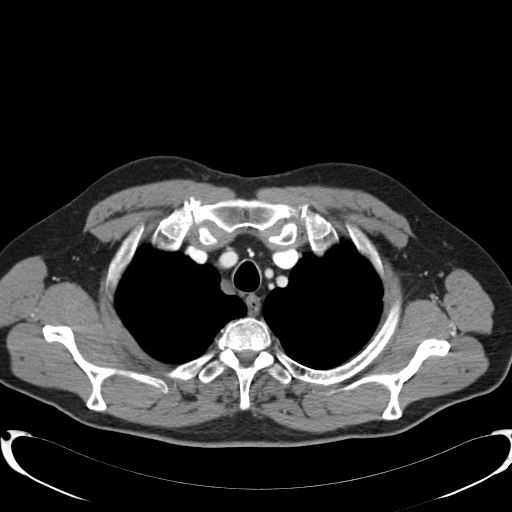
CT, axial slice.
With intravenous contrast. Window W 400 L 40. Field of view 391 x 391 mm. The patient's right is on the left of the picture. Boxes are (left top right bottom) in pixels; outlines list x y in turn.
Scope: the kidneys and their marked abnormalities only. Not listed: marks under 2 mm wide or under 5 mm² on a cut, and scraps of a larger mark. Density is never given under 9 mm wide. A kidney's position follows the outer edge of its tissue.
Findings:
This slice is roughly 28 cm above the level of the kidney and shows no kidney.